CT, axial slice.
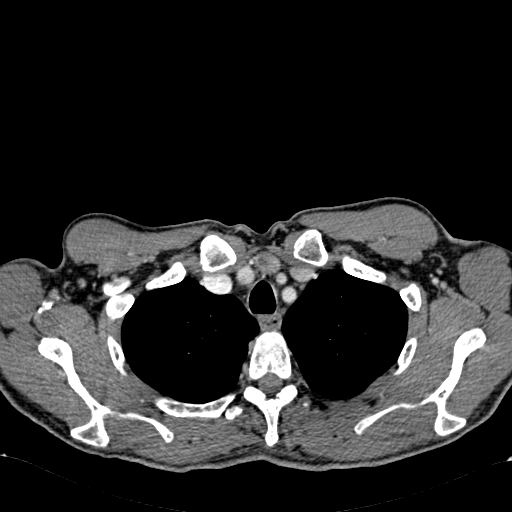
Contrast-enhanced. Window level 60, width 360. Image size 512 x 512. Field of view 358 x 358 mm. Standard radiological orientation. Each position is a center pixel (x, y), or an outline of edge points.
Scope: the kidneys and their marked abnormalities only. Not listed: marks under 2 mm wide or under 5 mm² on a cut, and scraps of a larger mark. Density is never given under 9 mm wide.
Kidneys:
This slice is about 24 cm above the level of the kidney and shows no kidney.